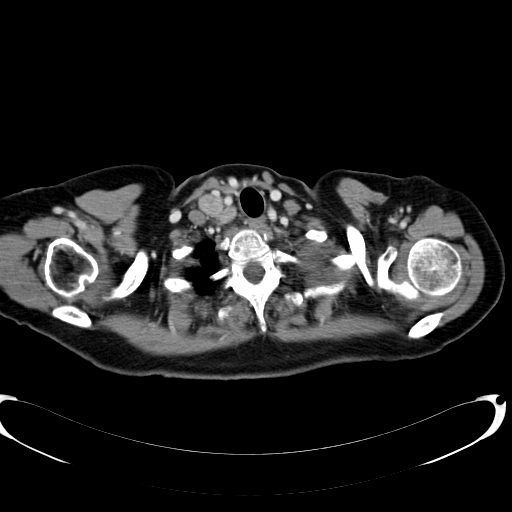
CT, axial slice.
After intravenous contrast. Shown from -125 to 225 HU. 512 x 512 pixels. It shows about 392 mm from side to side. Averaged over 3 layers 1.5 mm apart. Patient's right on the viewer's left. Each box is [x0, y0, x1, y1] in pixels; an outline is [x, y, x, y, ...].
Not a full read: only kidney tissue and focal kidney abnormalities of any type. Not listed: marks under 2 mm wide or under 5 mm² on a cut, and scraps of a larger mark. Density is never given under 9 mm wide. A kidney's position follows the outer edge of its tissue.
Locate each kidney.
This slice is about 25 cm above the level of the kidneys and shows no kidney.
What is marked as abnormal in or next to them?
None.